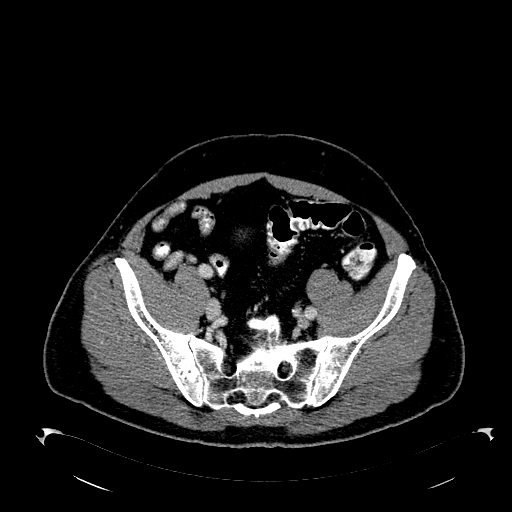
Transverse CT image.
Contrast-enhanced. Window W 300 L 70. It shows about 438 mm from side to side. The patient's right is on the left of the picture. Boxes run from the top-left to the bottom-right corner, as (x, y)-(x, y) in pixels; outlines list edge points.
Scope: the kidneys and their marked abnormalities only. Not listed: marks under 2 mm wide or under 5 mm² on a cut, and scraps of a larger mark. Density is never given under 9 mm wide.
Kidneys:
The slice lies below the level of the kidneys, by about 8 cm; no kidney tissue is cut.